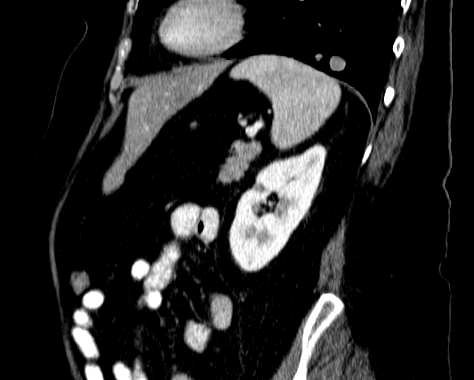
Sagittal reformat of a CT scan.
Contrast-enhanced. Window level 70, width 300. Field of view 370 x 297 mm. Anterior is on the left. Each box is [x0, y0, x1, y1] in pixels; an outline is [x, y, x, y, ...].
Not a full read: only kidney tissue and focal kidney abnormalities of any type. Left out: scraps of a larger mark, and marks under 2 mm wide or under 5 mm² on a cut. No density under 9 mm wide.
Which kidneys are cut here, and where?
Left kidney tissue: outline [316, 145, 320, 145, 325, 149, 325, 163, 321, 175, 320, 185, 305, 217, 301, 220, 292, 232, 283, 248, 267, 265, 256, 272, 244, 272, 235, 261, 230, 248, 230, 229, 236, 216, 239, 200, 244, 192, 252, 188, 259, 192, 263, 191, 263, 186, 260, 183, 256, 184, 256, 179, 260, 173, 270, 164, 279, 160, 299, 156].
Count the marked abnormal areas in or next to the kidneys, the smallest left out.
One.
- The left kidney has a focal abnormality of 0.8 x 0.8 cm, anterior part, at [253, 182, 265, 193].